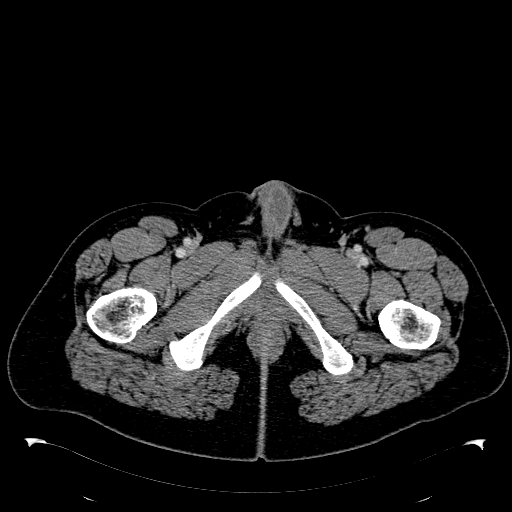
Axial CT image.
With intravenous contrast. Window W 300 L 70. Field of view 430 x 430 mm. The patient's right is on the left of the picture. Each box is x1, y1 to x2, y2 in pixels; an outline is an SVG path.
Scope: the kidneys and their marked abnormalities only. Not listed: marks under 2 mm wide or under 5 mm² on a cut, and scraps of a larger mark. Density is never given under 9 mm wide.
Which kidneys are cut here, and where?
This slice is about 25 cm below the level of the kidneys and shows no kidney.
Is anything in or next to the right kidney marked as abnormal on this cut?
No.
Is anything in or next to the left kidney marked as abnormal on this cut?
No.